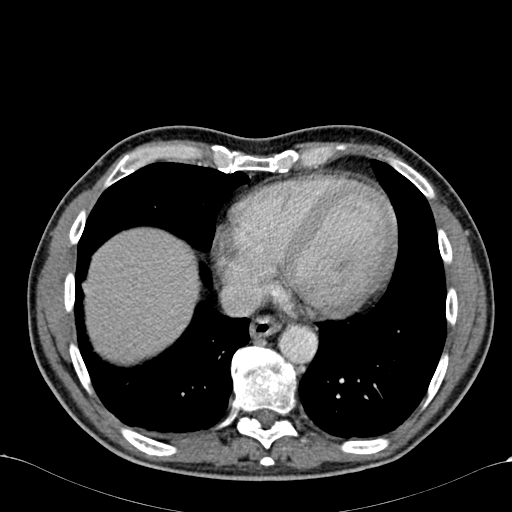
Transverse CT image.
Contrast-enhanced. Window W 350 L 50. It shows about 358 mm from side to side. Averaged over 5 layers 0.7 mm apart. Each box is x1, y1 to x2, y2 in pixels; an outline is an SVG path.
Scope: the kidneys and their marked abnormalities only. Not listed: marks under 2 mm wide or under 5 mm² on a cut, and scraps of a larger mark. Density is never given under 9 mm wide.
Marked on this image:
No kidney is on this slice, which lies about 8 cm above the level of the kidney.